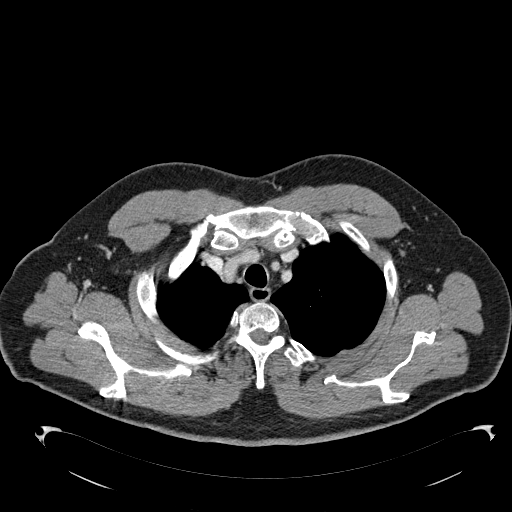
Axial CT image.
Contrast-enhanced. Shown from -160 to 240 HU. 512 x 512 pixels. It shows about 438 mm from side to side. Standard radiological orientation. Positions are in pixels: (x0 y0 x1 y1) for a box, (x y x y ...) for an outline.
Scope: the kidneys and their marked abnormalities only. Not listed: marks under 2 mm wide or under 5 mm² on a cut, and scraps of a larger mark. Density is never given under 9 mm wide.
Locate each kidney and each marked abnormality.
The slice lies above the level of the kidneys, by about 25 cm; no kidney tissue is cut.